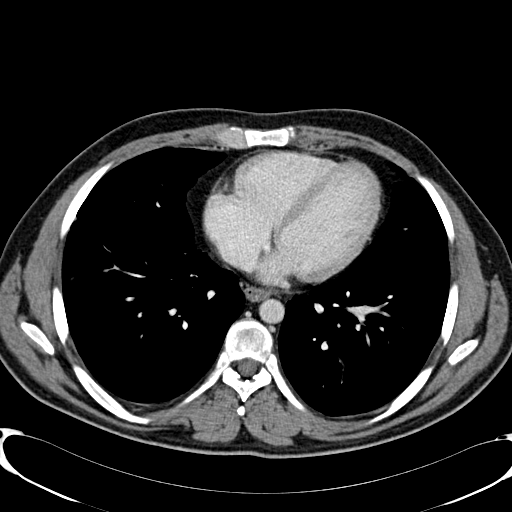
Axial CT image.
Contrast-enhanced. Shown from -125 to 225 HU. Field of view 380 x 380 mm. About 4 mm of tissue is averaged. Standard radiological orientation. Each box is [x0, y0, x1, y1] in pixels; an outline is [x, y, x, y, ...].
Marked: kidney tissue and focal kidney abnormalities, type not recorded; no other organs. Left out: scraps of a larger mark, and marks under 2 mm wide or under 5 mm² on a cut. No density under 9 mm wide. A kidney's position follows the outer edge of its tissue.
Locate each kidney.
This slice is roughly 9 cm above the level of the kidneys and shows no kidney.
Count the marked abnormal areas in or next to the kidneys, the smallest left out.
None.